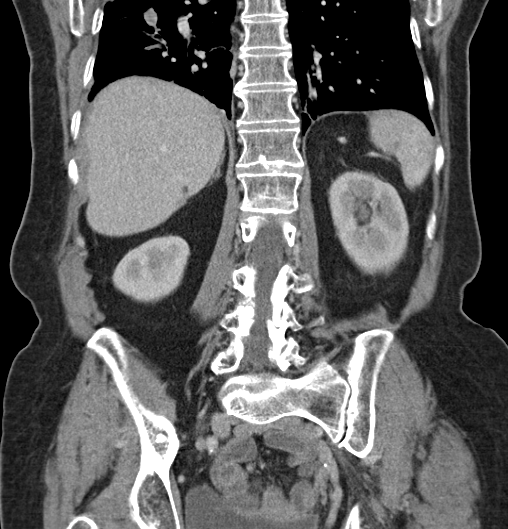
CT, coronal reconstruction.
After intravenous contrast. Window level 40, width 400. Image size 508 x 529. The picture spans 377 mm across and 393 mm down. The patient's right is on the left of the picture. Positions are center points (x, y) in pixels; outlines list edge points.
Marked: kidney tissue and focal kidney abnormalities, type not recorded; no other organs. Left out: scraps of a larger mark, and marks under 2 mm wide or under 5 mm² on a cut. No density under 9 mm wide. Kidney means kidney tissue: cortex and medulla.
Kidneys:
Right kidney tissue: outline (167, 235) (179, 236) (189, 244) (189, 258) (185, 264) (185, 271) (181, 282) (174, 290) (156, 301) (142, 301) (133, 295) (126, 295) (116, 285) (114, 281) (115, 272) (121, 259) (131, 250) (141, 244) (153, 238). Left kidney tissue: outline (356, 172) (364, 173) (368, 176) (392, 185) (396, 189) (396, 193) (405, 208) (408, 216) (410, 226) (409, 240) (404, 250) (403, 256) (388, 270) (381, 271) (378, 273) (358, 267) (347, 255) (338, 228) (332, 219) (329, 194) (331, 184) (343, 174).
No focal abnormality is marked in either kidney on this image.